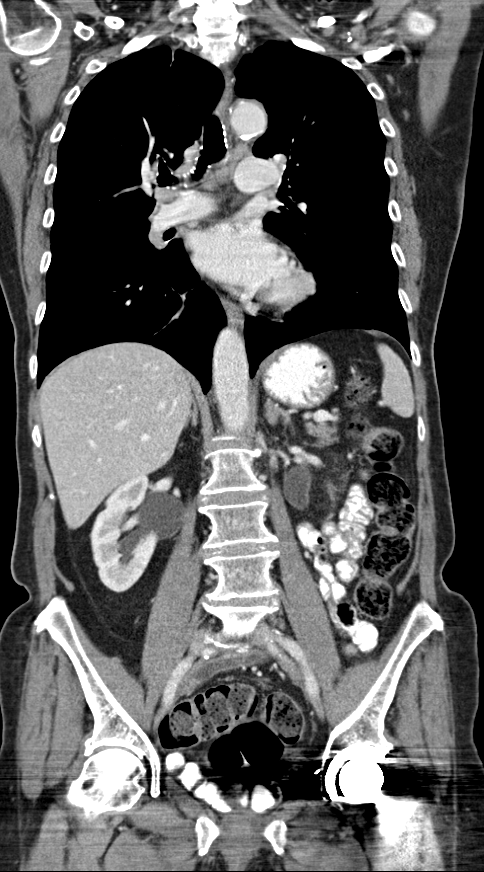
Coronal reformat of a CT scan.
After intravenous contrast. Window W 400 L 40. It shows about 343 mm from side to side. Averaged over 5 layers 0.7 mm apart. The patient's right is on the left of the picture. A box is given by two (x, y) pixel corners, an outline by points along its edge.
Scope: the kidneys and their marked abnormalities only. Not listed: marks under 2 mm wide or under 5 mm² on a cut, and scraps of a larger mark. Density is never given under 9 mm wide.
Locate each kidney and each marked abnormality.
Right kidney tissue: (90, 472)-(159, 594). Only the very edge of the left kidney is cut.
The right kidney shows no marked focal abnormality here.